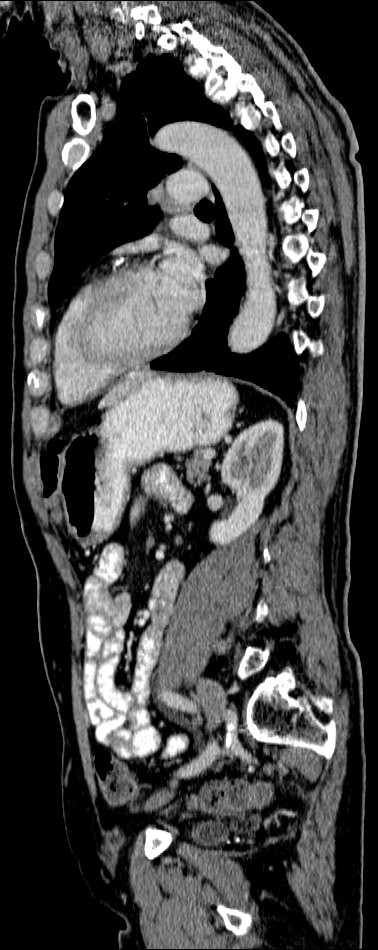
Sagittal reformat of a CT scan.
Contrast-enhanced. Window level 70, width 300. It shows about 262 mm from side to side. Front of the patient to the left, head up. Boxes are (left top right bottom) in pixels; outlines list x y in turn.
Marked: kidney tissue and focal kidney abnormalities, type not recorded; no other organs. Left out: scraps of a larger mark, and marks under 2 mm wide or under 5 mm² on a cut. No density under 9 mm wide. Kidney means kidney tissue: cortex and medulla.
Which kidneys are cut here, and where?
Left kidney tissue: (207 418 285 545).
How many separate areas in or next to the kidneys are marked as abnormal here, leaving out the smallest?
None.
The left kidney shows no marked abnormality here.